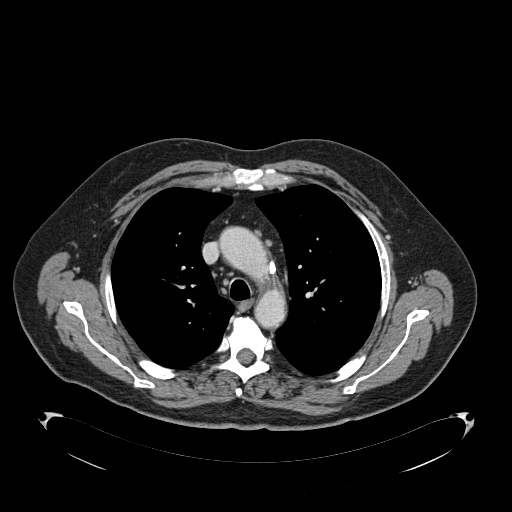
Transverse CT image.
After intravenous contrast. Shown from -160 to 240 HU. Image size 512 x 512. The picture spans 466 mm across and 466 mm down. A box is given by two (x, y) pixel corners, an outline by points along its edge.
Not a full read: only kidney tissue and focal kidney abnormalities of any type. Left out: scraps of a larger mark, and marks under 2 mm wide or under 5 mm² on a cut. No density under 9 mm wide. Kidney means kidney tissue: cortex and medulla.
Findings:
This slice is roughly 23 cm above the level of the kidneys and shows no kidney.